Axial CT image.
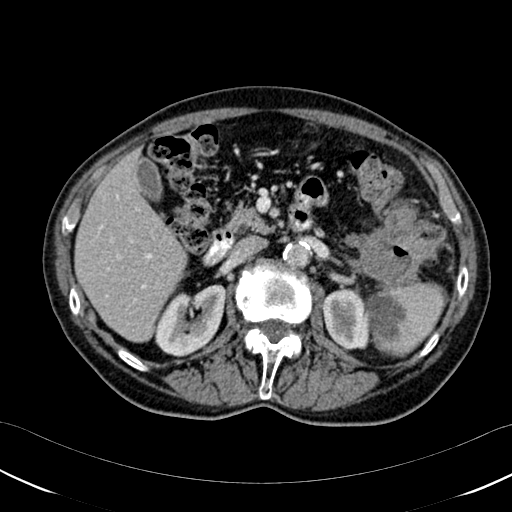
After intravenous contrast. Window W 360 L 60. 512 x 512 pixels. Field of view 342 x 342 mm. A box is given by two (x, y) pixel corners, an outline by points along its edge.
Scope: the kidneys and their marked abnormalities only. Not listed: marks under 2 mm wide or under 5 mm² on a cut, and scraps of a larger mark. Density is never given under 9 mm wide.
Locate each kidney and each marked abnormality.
Right kidney tissue: outline (210, 286) (222, 286) (226, 292) (225, 310) (223, 311) (222, 320) (220, 321) (220, 325) (217, 329) (216, 334) (205, 346) (197, 350) (196, 352) (191, 353) (190, 355) (168, 355) (164, 350) (160, 349) (159, 345) (157, 344) (157, 326) (159, 325) (160, 319) (165, 313) (166, 308) (178, 295) (191, 296) (191, 305) (190, 303) (189, 309) (187, 311) (186, 316) (184, 316) (186, 317) (188, 324) (191, 325) (192, 320) (197, 319) (202, 312) (201, 310) (195, 310) (194, 304) (193, 307) (192, 296) (194, 299) (195, 295) (197, 295) (199, 292), at the level of its upper pole. Left kidney tissue: outline (339, 290) (350, 290) (354, 292) (365, 309) (368, 321) (367, 345) (365, 348) (359, 347) (357, 349) (346, 349) (341, 347) (331, 337) (326, 327) (323, 314) (324, 300) (330, 294), at the level of its upper pole.
No focal abnormality is marked in either kidney on this image.